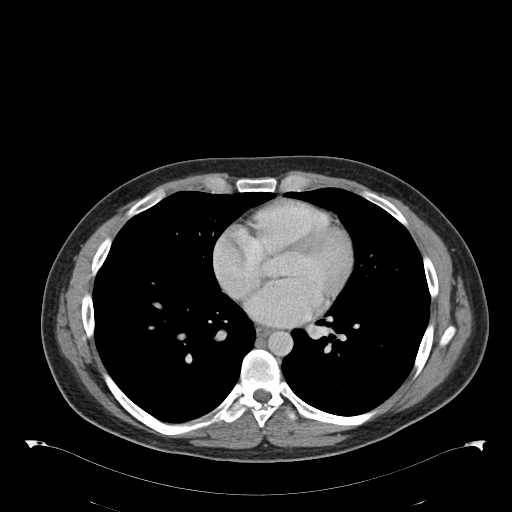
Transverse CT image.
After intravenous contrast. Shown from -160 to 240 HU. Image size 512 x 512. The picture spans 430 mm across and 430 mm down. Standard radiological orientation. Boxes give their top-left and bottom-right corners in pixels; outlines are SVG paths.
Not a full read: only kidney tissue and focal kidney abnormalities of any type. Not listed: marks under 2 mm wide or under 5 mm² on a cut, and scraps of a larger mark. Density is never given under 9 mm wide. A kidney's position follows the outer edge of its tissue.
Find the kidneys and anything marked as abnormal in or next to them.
No kidney is on this slice, which lies about 11 cm above the level of the kidneys.